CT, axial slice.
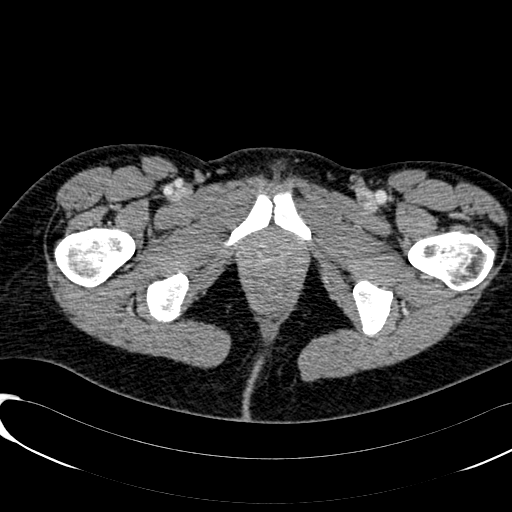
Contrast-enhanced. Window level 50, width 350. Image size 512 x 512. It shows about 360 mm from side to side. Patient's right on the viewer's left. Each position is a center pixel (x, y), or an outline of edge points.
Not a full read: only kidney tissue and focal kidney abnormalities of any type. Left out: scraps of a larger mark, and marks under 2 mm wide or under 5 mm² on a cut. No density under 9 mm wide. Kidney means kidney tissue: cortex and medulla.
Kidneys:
No kidney is on this slice, which lies roughly 20 cm below the level of the kidneys.